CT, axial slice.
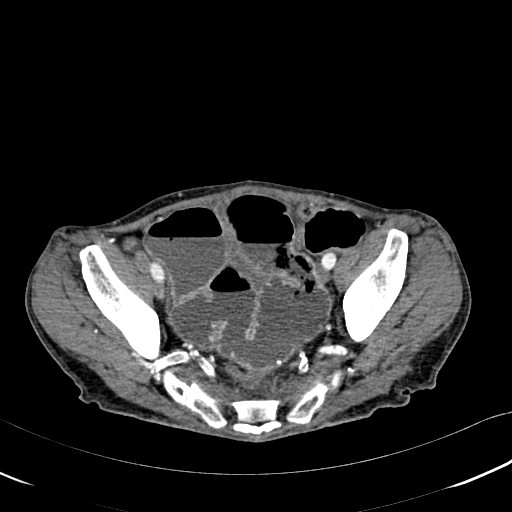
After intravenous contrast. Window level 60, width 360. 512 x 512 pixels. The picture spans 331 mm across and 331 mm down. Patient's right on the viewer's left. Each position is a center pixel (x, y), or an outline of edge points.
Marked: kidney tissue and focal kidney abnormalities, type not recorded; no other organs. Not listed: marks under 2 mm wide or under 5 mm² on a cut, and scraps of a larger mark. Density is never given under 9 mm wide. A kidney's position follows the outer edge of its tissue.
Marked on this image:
No kidney is on this slice, which lies about 14 cm below the level of the kidneys.